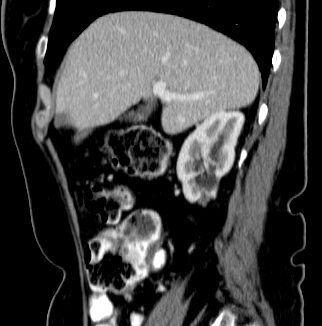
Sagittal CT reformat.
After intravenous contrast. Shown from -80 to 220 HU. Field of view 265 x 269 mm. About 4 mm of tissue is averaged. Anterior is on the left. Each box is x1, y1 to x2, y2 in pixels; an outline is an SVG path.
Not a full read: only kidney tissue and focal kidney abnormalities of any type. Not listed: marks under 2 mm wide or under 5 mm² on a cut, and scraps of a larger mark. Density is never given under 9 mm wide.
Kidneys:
Right kidney tissue: outline M220 111H238L244 115V122L241 127V132L237 141V145L234 149L235 158L232 163V168L224 176L217 177L211 166H210L207 169L204 168L203 162L202 160L197 169L196 179L198 184L204 189V194L200 202H190L184 195L182 184L177 176V160L187 137L206 118Z.
No focal abnormality is marked in the right kidney on this image.